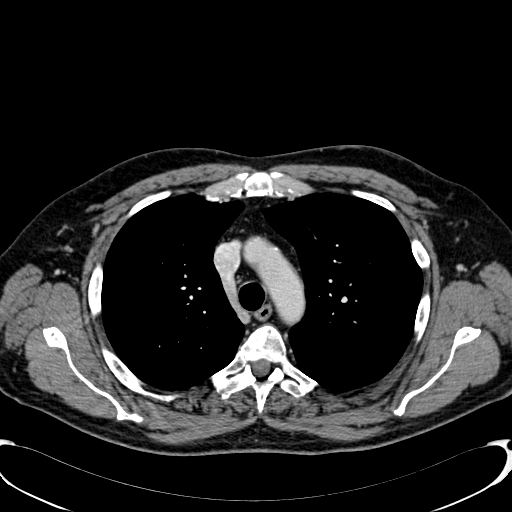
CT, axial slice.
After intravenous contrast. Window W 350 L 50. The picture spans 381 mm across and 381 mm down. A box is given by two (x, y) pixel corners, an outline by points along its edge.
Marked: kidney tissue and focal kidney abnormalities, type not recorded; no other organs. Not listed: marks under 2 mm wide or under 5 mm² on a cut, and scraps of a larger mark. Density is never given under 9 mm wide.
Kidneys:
This slice is roughly 22 cm above the level of the kidneys and shows no kidney.